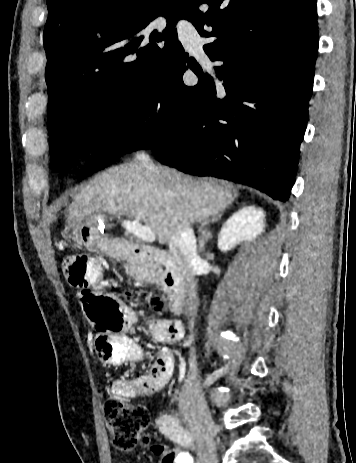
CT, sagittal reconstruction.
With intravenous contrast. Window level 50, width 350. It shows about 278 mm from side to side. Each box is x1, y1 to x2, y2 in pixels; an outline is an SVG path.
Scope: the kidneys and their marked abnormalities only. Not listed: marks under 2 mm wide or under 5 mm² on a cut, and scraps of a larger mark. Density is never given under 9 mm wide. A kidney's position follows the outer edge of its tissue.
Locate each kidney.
Right kidney tissue: outline M246 207L261 209L265 214V232L256 237L253 242H247L245 239H242L236 245L227 247L224 250L219 249L218 239L223 227L230 218L240 211V209Z.
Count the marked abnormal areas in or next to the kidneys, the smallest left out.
None.
No focal lesion is recorded in the right kidney on this cut.